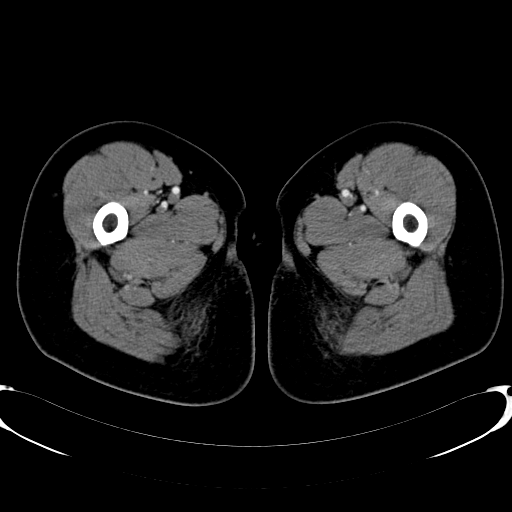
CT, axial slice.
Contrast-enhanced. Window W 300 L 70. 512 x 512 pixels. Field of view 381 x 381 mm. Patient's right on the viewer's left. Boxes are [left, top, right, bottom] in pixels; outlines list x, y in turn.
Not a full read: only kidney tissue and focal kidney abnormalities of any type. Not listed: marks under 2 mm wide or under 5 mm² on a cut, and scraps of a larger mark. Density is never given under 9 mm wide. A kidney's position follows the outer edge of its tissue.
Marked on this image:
This slice is roughly 23 cm below the level of the kidneys and shows no kidney.